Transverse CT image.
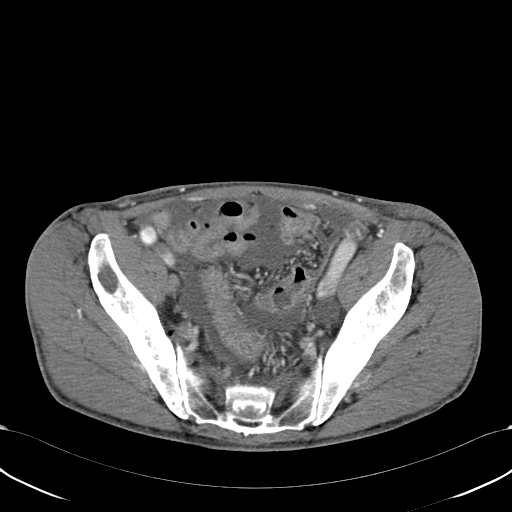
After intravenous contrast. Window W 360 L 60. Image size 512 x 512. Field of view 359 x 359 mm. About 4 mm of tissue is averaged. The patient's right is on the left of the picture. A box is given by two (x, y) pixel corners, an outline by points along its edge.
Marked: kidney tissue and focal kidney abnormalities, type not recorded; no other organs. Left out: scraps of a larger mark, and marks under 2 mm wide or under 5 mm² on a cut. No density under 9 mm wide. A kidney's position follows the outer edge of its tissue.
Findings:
The slice lies below the level of the kidney, by roughly 10 cm; no kidney tissue is cut.